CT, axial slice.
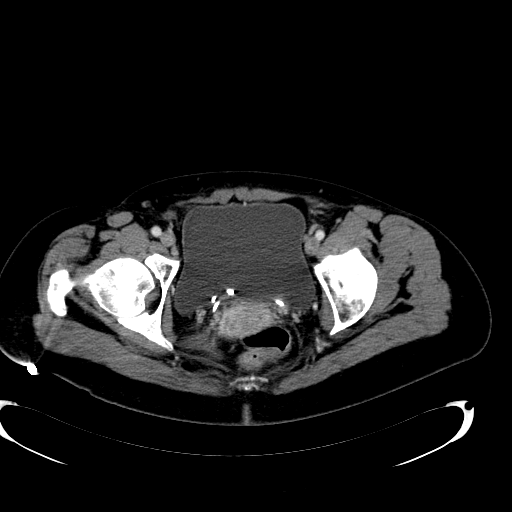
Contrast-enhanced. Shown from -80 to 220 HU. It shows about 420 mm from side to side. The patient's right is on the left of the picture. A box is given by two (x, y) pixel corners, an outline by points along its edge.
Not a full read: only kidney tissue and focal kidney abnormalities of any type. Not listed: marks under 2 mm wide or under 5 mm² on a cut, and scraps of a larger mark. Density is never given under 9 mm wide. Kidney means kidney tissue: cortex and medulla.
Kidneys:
No kidney is on this slice, which lies about 17 cm below the level of the kidneys.